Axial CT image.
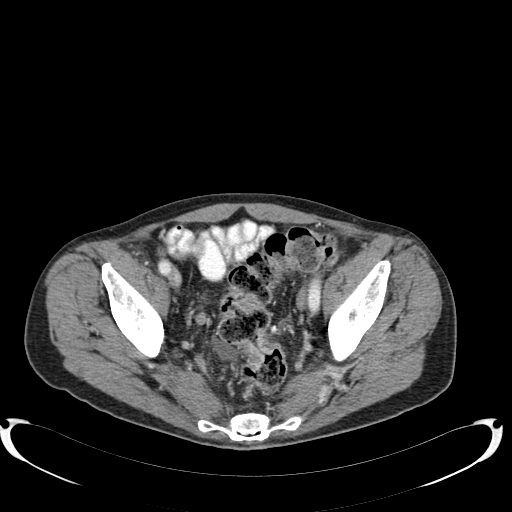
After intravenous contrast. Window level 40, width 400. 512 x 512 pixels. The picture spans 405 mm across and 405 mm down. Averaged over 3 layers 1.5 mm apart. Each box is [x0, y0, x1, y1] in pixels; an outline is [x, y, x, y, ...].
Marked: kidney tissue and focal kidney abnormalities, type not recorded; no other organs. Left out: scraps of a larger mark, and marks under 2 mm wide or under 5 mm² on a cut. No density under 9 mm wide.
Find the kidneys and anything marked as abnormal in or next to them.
No kidney is on this slice, which lies about 10 cm below the level of the kidney.